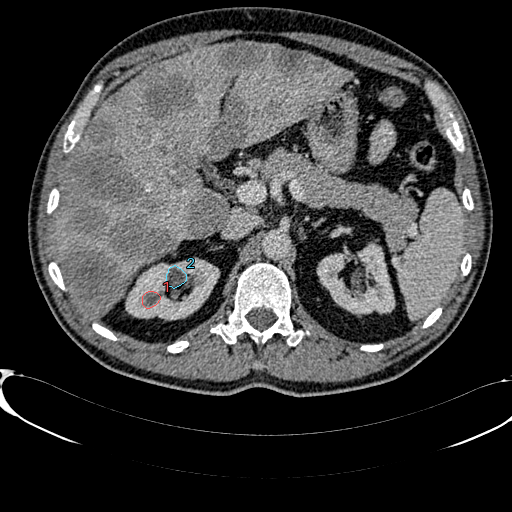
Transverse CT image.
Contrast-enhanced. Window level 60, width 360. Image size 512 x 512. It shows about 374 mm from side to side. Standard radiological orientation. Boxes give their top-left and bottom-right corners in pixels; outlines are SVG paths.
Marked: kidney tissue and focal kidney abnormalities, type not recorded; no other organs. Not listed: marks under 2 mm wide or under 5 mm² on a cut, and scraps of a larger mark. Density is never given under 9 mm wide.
The right renal parenchyma is at x1=124 y1=256 x2=222 y2=322. Left kidney tissue: x1=315 y1=242 x2=396 y2=317.
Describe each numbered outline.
1. 12 x 9 mm focal lesion of the right kidney, lateral part, about 15 HU inside, lower than the kidney tissue beside it (about 125 HU).
2. Focal lesion of the right kidney, anterior part, 14 x 13 mm, average density 10 HU, near water density.